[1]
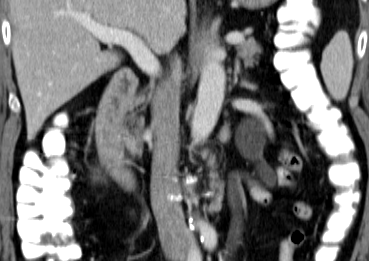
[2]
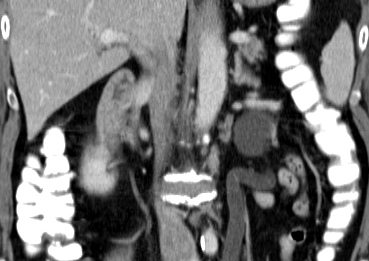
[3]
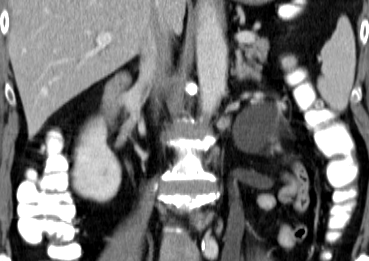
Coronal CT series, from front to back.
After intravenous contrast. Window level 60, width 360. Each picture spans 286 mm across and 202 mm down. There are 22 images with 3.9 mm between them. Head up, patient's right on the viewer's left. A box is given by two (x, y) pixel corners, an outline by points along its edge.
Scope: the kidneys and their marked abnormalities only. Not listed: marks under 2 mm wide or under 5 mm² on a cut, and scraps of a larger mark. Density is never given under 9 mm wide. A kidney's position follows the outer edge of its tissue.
Right kidney: first seen on image 2. Images 1 to 3: no lesion recorded.
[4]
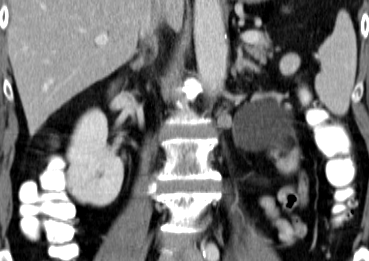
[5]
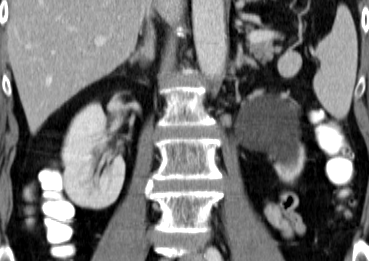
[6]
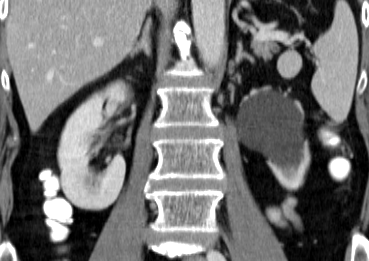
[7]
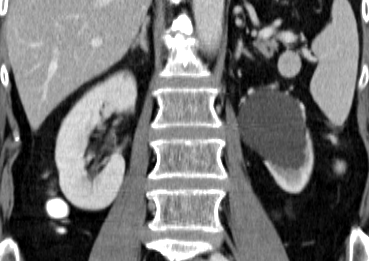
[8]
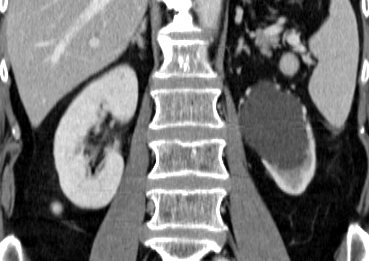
The left kidney comes into view on image 4. On image 4, right kidney (66, 108)-(125, 207) and left kidney (275, 150)-(301, 176). No lesion is marked on images 4 to 8.
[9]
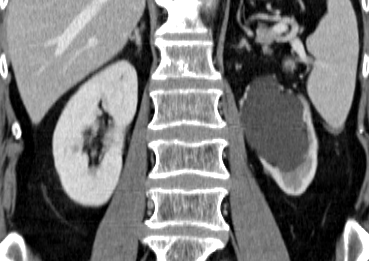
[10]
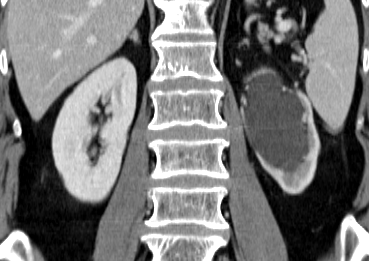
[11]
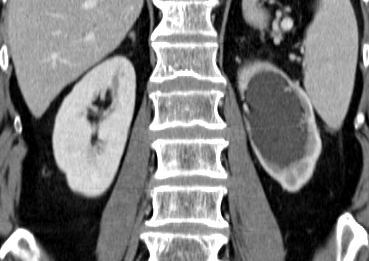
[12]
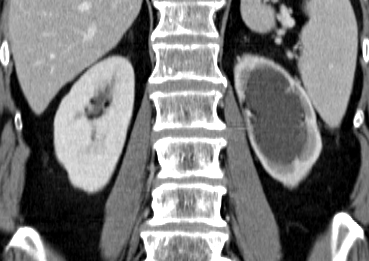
On image 9, right kidney (51, 59)-(140, 208) and left kidney (258, 98)-(320, 199). Images 9 to 12: no lesion recorded.
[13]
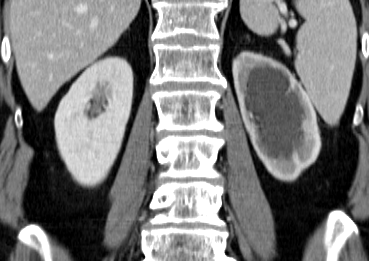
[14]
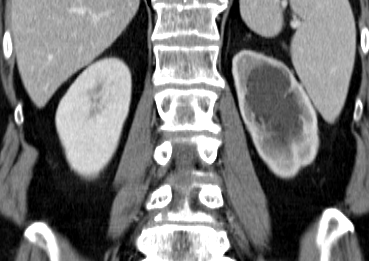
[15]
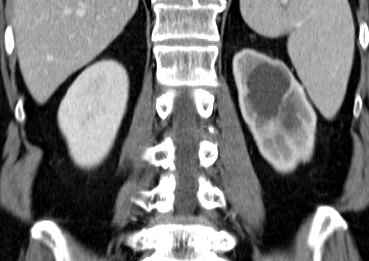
Image 13: right kidney (52, 54)-(135, 187) and left kidney (230, 49)-(323, 184). No lesion is marked on images 13 to 15.
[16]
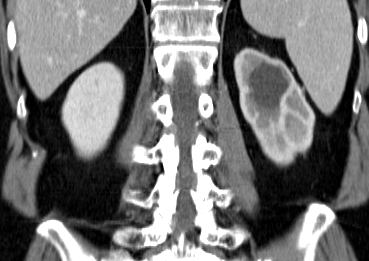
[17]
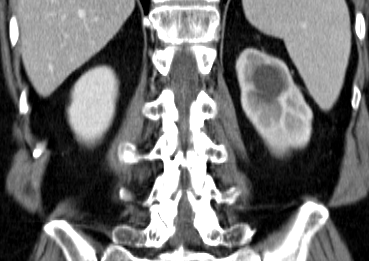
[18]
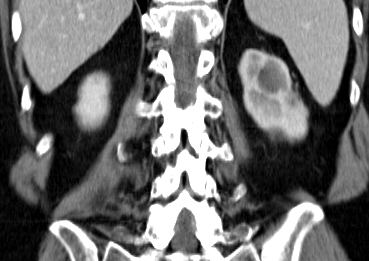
On image 16, right kidney (60, 61)-(126, 157) and left kidney (232, 46)-(316, 165). No lesion is marked on images 16 to 18. The right kidney ends on image 18.
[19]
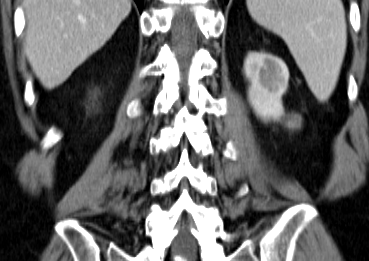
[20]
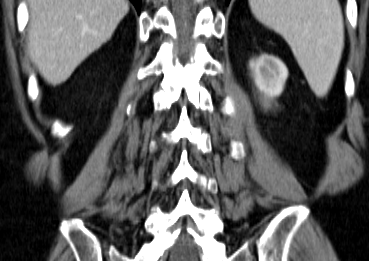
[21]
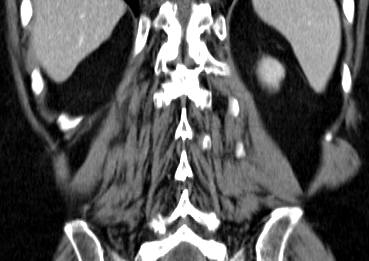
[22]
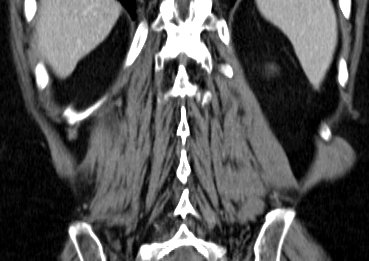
No lesion is marked on images 19 to 22. Left kidney: last seen on image 21.
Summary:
The right kidney measures about 12.5 cm from pole to pole (tissue volume about 190 mL), with no marked lesions.
The left kidney measures about 12.5 cm from pole to pole (tissue volume about 110 mL), with no marked lesions.